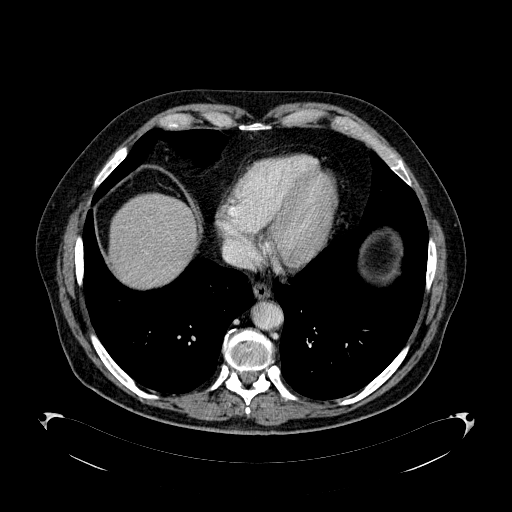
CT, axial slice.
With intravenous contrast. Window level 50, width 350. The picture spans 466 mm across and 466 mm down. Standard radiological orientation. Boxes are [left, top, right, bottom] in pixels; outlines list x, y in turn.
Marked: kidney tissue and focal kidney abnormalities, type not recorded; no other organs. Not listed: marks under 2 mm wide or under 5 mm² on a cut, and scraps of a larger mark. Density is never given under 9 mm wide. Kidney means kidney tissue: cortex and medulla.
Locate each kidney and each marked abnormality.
The slice lies above the level of the kidneys, by about 11 cm; no kidney tissue is cut.